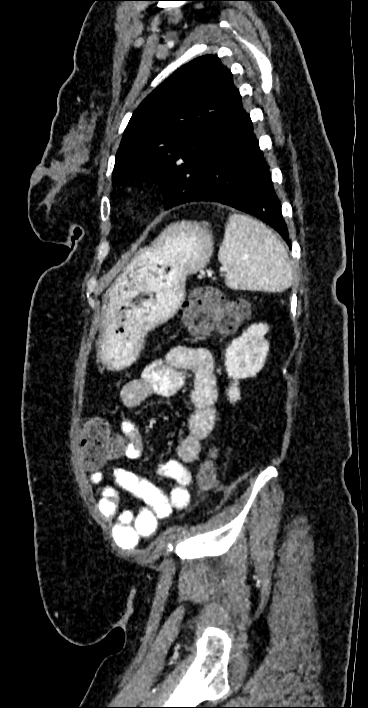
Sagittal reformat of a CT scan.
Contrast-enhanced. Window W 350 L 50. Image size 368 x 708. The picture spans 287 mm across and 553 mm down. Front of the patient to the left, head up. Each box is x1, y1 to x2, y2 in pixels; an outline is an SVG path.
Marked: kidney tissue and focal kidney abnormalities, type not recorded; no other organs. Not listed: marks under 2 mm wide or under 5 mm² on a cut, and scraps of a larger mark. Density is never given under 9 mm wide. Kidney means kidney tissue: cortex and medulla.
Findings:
Left kidney x1=223 y1=322 x2=270 y2=403.
No lesion is recorded in the left kidney on this cut.